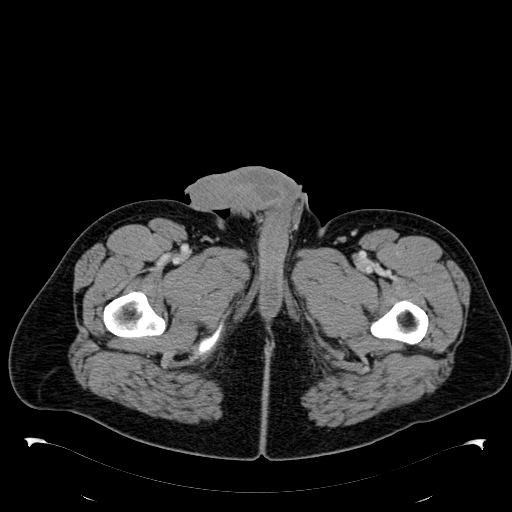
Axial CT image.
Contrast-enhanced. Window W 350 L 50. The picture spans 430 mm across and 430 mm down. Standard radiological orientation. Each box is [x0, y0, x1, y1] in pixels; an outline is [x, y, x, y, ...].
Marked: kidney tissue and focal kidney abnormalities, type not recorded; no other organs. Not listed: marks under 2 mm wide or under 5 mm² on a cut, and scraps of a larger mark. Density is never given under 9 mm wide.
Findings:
No kidney is on this slice, which lies roughly 28 cm below the level of the kidneys.